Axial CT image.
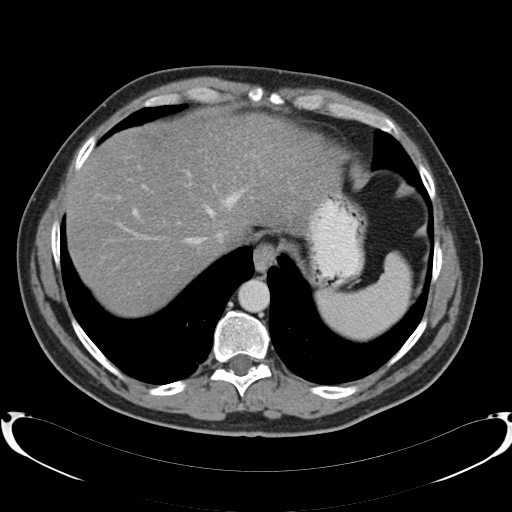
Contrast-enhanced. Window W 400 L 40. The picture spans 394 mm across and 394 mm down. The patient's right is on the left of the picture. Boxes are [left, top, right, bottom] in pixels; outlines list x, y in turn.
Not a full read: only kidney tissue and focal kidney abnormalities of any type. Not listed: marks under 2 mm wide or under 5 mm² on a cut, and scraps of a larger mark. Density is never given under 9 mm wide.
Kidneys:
No kidney is on this slice, which lies roughly 5 cm above the level of the kidneys.